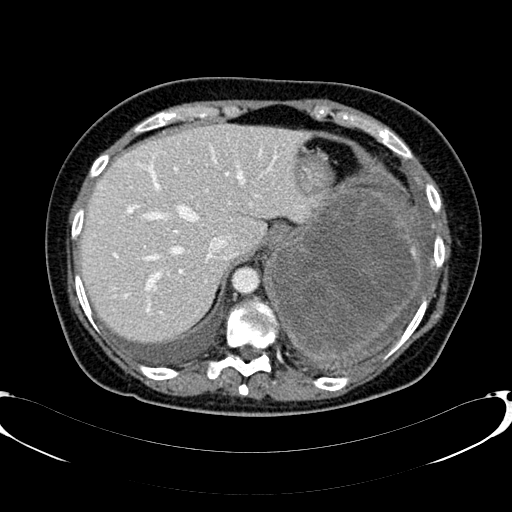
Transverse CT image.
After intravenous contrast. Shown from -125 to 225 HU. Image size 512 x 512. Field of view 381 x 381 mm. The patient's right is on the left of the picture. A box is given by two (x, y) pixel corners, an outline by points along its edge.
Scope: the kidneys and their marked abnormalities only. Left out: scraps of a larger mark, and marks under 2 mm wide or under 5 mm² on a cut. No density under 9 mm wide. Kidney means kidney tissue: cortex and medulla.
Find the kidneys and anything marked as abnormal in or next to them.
The slice lies above the level of the kidneys, by less than 3 cm; no kidney tissue is cut.